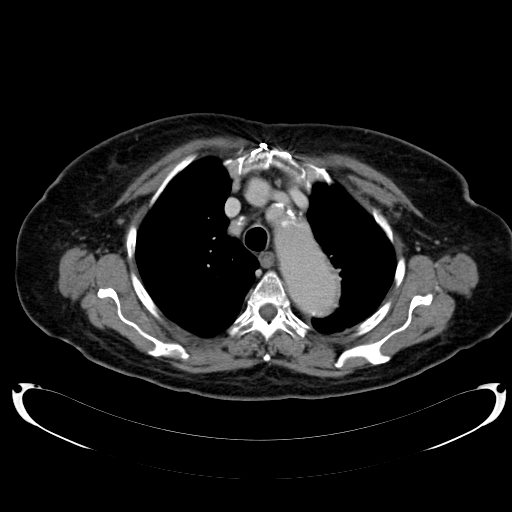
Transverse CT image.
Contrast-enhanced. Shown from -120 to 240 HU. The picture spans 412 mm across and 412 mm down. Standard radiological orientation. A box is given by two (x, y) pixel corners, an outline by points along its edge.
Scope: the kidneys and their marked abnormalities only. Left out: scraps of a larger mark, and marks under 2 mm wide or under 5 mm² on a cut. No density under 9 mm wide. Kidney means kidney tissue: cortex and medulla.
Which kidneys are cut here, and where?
This slice is roughly 20 cm above the level of the kidneys and shows no kidney.
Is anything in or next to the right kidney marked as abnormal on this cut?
No.
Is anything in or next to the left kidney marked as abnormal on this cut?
No.